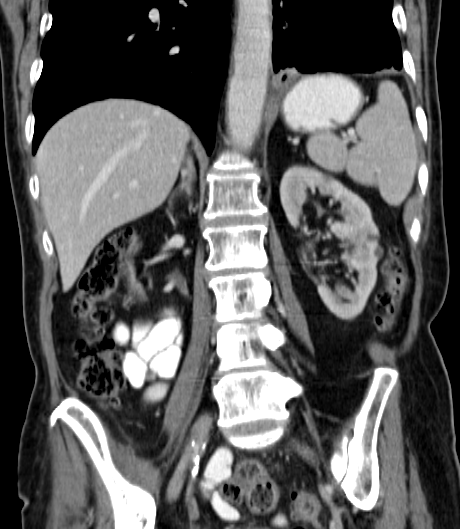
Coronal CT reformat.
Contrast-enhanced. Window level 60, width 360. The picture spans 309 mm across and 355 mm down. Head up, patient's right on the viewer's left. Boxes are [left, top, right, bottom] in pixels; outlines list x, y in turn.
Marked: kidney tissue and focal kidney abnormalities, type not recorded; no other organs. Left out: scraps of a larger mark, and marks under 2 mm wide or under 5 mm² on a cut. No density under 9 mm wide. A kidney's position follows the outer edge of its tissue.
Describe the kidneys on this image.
Right kidney tissue: [127, 267, 144, 297]. Left kidney tissue: outline [293, 166, 304, 166, 318, 170, 327, 179, 336, 179, 345, 187, 354, 192, 368, 206, 372, 218, 379, 230, 378, 235, 369, 236, 369, 237, 372, 240, 377, 240, 379, 242, 375, 250, 375, 255, 378, 259, 376, 267, 376, 283, 363, 311, 352, 321, 343, 321, 341, 319, 338, 319, 322, 301, 322, 298, 318, 292, 319, 281, 324, 281, 329, 287, 333, 289, 335, 289, 339, 285, 343, 285, 351, 290, 354, 287, 355, 281, 358, 277, 356, 272, 345, 260, 346, 245, 340, 239, 334, 236, 336, 227, 343, 219, 341, 214, 342, 207, 337, 201, 333, 201, 330, 197, 323, 196, 318, 190, 316, 190, 308, 194, 306, 202, 301, 211, 300, 221, 296, 225, 290, 223, 287, 219, 284, 207, 282, 205, 280, 197, 280, 184, 287, 170].
Left renal focal lesion, at [297, 246, 314, 258]; only its edge is cut here. Left renal focal lesion, at [322, 169, 334, 181]; only its edge is cut here. The left kidney has a focal lesion of 8 x 5 mm, lateral interpolar region, at [367, 233, 381, 242]. The left kidney has a focal lesion of 10 x 7 mm, lateral part, at [373, 243, 385, 260].
The right kidney shows no marked focal lesion here.